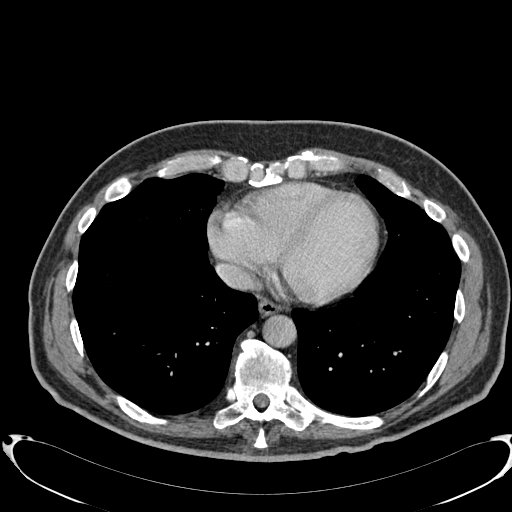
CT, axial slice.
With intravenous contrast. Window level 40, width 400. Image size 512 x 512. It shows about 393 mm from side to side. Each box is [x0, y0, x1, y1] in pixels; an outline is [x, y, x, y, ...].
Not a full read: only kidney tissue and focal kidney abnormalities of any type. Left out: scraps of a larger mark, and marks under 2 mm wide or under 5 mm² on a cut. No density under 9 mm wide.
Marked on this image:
No kidney is on this slice, which lies about 9 cm above the level of the kidneys.